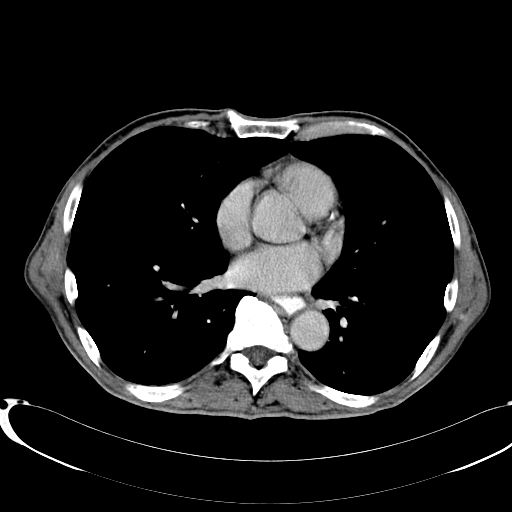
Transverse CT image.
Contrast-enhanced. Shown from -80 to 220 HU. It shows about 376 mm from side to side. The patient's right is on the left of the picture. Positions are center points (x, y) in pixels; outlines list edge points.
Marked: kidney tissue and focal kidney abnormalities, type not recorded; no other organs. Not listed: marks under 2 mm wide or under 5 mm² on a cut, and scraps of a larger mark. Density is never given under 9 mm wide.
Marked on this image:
The slice lies above the level of the kidneys, by about 9 cm; no kidney tissue is cut.